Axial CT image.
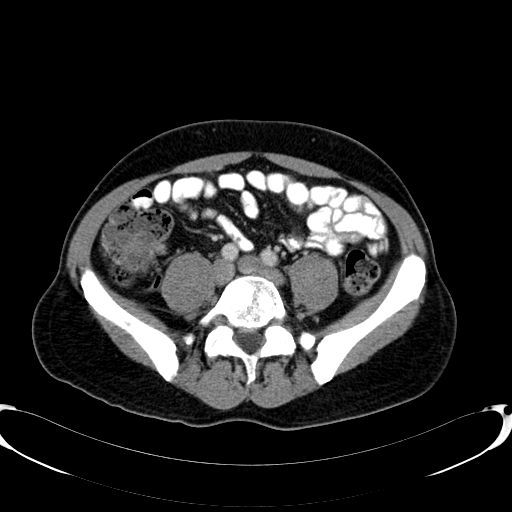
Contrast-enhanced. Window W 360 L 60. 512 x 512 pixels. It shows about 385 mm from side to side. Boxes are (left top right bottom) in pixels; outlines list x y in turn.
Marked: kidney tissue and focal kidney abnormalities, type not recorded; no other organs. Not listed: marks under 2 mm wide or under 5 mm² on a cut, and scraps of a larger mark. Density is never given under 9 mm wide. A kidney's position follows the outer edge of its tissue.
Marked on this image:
This slice is roughly 4 cm below the level of the kidneys and shows no kidney.